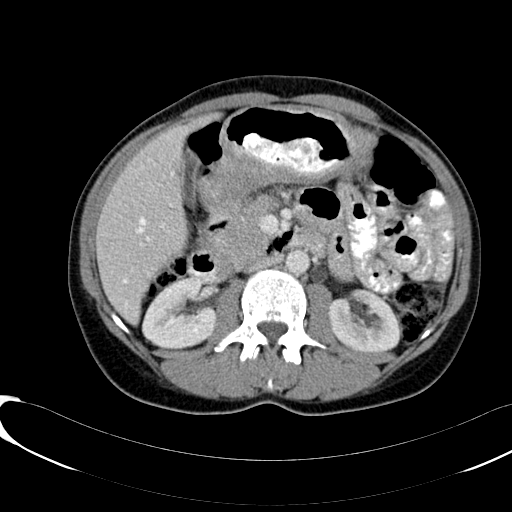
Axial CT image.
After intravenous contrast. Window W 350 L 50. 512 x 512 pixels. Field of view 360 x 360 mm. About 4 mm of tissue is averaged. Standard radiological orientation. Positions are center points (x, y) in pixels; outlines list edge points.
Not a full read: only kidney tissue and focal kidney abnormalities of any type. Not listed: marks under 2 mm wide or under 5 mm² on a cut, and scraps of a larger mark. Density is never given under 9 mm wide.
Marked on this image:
Right kidney tissue: outline (191, 277) (201, 277) (201, 290) (199, 291) (198, 296) (186, 300) (185, 303) (179, 307) (178, 313) (183, 314) (186, 317) (191, 317) (197, 314) (202, 309) (212, 309) (214, 311) (215, 316) (215, 323) (212, 333) (202, 343) (196, 344) (195, 346) (191, 347) (168, 348) (158, 346) (157, 344) (152, 343) (145, 337) (145, 335) (142, 332) (142, 325) (146, 315) (146, 311) (158, 296) (158, 294) (163, 292) (166, 287) (178, 282) (179, 280) (190, 279), at the level of its interpolar region. Left kidney tissue: outline (356, 289) (363, 289) (367, 292) (375, 294) (376, 296) (383, 299) (393, 309) (395, 315) (397, 316) (400, 327) (400, 341) (393, 350) (385, 351) (384, 353) (363, 353) (362, 351) (353, 350) (352, 348) (348, 347) (334, 333) (330, 317) (330, 310) (331, 305) (335, 300) (347, 299) (350, 302) (351, 315) (358, 323) (367, 327) (373, 323) (375, 319) (373, 316) (371, 316) (370, 312) (368, 311) (368, 308) (364, 303) (362, 300) (360, 302) (359, 300) (358, 303) (355, 300) (351, 299) (351, 293) (355, 292).
No focal abnormality is marked in either kidney on this image.